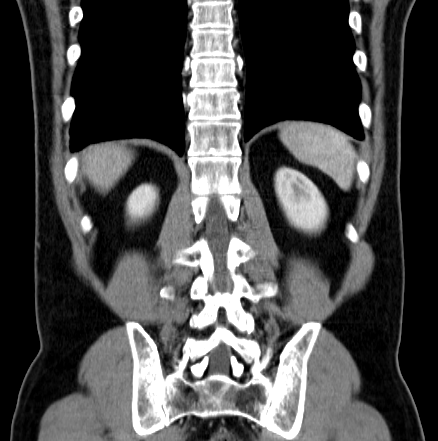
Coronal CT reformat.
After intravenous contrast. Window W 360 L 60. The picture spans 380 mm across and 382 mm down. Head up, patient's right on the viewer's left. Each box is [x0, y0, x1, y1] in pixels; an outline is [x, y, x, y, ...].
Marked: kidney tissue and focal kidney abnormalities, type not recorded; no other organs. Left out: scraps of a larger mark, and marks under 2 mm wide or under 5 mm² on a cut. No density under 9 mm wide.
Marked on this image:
Right kidney tissue: outline [143, 183, 151, 183, 154, 185, 158, 193, 158, 201, 154, 209, 154, 212, 149, 218, 145, 221, 135, 222, 130, 219, 130, 215, 127, 213, 126, 202, 131, 193]. Left kidney tissue: outline [284, 167, 296, 169, 303, 173, 319, 189, 327, 204, 328, 211, 328, 218, 323, 228, 315, 232, 306, 232, 294, 227, 288, 220, 275, 191, 274, 179, 277, 170].
No focal abnormality is recorded in either kidney on this cut.